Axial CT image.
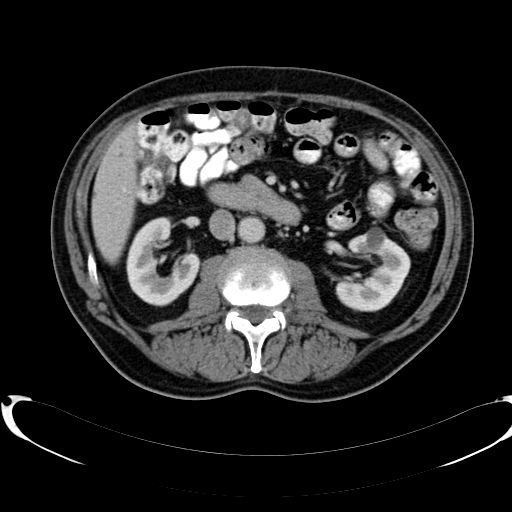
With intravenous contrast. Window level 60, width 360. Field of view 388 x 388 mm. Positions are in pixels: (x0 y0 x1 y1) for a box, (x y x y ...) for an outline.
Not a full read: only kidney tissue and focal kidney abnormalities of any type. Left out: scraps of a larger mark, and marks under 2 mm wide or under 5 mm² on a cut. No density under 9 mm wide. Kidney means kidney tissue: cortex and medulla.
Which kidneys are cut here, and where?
Right kidney tissue: outline (160 218 166 218 170 220 170 232 168 239 159 243 157 247 155 247 153 250 153 256 157 260 156 271 158 275 161 277 169 276 172 273 174 267 176 266 177 261 181 260 183 256 188 255 189 253 194 253 198 256 199 268 197 276 195 277 194 281 191 283 189 288 185 292 180 294 176 300 166 305 153 305 149 304 148 302 145 302 142 298 137 296 133 292 131 283 129 282 127 268 129 249 131 248 133 240 135 239 136 235 139 233 141 228 146 224 151 222 152 220), cut through its middle third. Left kidney tissue: outline (368 231 368 241 372 247 379 247 384 239 385 234 390 240 395 242 405 251 411 263 408 275 405 278 395 298 388 305 379 310 374 311 358 310 347 306 339 299 335 292 336 284 342 283 339 283 340 281 349 281 344 283 348 284 361 285 372 275 373 272 380 265 380 258 375 254 357 253 356 251 351 251 349 248 349 242 351 240 363 235), at the level of its middle third.
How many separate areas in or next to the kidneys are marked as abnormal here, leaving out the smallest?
One.
Focal lesion of the left kidney, anterior part, 1.6 x 1.3 cm, at (367 227 385 249); attenuation near 25 HU, hypodense to the adjacent parenchyma (110 HU).
No focal abnormality is marked in the right kidney on this image.